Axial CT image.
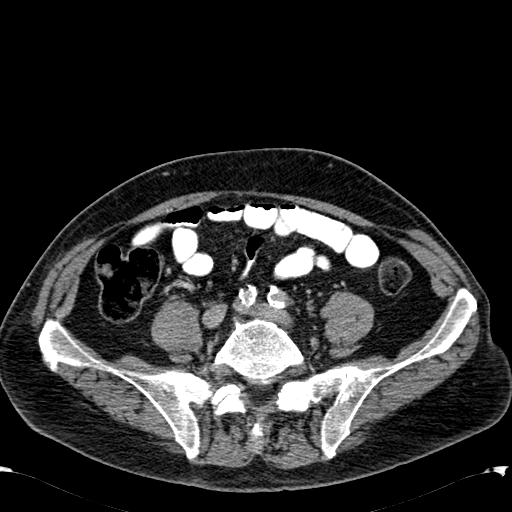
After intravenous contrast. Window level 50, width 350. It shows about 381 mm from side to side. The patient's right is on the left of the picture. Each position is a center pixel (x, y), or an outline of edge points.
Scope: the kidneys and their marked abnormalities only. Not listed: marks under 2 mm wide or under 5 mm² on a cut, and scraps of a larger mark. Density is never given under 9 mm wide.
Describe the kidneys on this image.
The slice lies below the level of the kidneys, by roughly 6 cm; no kidney tissue is cut.